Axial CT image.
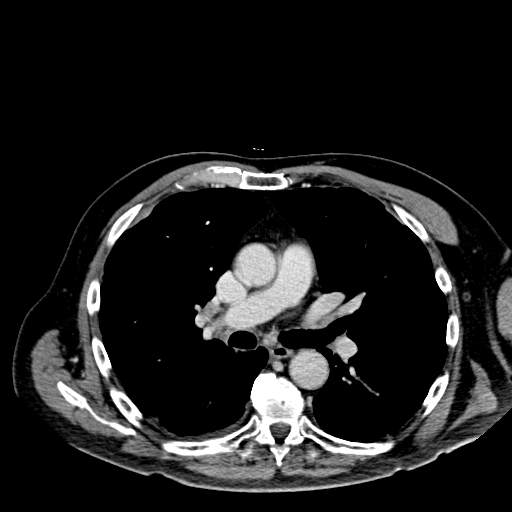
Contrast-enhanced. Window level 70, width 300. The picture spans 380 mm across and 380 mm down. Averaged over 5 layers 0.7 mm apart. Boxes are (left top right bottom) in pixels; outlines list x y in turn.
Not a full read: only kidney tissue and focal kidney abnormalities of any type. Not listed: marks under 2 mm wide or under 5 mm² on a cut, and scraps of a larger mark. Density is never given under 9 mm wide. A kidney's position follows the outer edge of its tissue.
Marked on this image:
No kidney is on this slice, which lies about 15 cm above the level of the kidney.